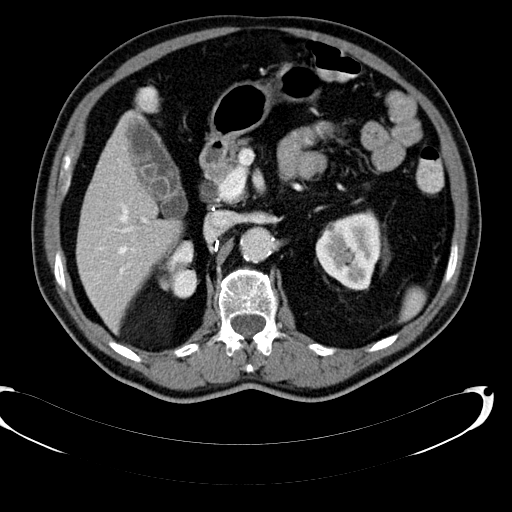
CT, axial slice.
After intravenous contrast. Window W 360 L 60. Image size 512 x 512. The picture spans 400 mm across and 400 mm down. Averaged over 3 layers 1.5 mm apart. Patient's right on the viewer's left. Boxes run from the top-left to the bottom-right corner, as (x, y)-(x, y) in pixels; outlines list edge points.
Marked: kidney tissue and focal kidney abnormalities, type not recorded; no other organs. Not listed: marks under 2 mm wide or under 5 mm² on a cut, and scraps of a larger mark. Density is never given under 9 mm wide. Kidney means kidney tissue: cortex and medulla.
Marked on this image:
The right kidney is not seen on this cut. Left kidney (314, 210)-(382, 291), at the level of its upper pole.
| Finding | Site and notes | Size | Density | Location |
|---|---|---|---|---|
| lesion, left kidney | anteromedial part | 0.5 x 0.5 cm | - | (326, 222)-(334, 231) |